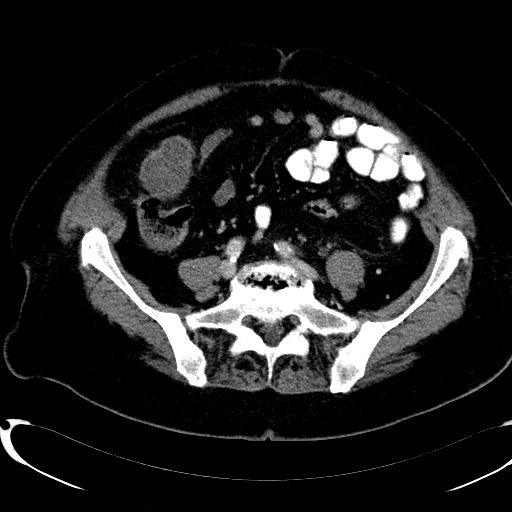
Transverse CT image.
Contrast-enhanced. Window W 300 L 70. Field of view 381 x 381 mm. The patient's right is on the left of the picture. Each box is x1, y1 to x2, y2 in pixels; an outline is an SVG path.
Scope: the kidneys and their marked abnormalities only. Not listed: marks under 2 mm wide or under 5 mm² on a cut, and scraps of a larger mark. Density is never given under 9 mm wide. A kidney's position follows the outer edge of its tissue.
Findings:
The slice lies below the level of the kidneys, by about 4 cm; no kidney tissue is cut.